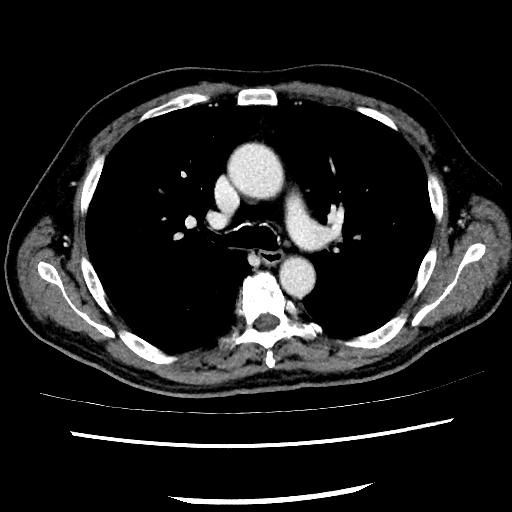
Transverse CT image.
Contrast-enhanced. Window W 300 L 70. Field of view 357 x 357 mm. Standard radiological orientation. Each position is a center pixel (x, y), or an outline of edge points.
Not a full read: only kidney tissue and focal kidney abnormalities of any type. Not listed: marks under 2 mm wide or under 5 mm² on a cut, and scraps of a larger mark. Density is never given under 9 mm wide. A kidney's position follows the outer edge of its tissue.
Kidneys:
The slice lies above the level of the kidneys, by about 16 cm; no kidney tissue is cut.